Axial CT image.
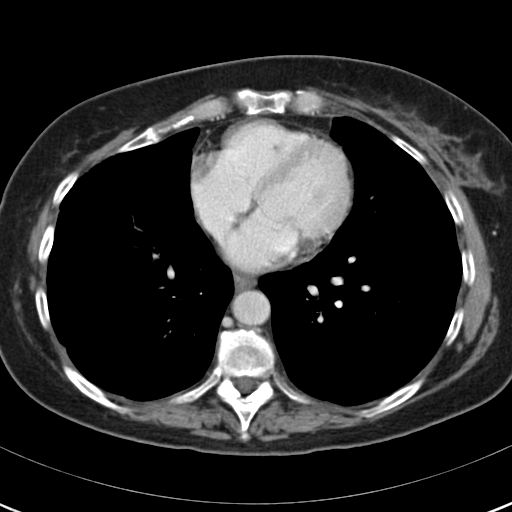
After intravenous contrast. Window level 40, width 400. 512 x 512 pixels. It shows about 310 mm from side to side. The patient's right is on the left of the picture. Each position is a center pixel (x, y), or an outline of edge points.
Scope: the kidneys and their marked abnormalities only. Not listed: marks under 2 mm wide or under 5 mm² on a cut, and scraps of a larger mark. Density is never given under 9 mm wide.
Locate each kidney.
This slice is about 8 cm above the level of the kidneys and shows no kidney.
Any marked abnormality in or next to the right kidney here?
No.
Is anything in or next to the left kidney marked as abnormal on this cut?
No.